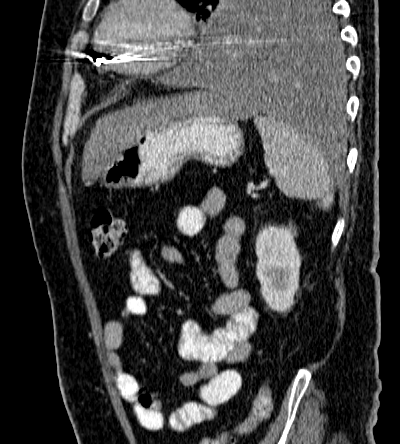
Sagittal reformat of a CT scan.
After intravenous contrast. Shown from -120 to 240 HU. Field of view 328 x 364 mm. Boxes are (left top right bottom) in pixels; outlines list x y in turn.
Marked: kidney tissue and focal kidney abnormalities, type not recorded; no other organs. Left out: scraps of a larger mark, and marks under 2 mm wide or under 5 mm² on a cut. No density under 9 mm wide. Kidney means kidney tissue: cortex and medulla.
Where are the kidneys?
Left kidney tissue: outline (267 227 292 227 295 233 295 242 297 250 301 256 300 285 298 287 298 291 294 294 295 298 293 300 293 305 291 309 286 313 277 313 273 309 269 309 267 303 262 296 261 283 258 280 257 276 258 259 256 254 256 241 258 235).
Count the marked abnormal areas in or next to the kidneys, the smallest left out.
None to list on this cut.